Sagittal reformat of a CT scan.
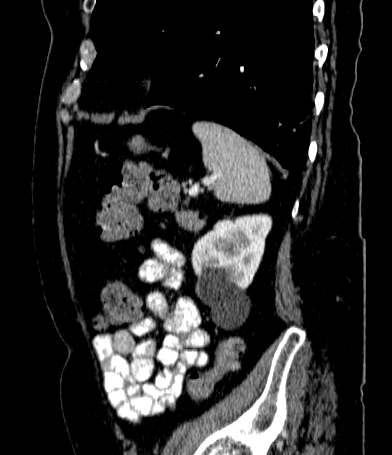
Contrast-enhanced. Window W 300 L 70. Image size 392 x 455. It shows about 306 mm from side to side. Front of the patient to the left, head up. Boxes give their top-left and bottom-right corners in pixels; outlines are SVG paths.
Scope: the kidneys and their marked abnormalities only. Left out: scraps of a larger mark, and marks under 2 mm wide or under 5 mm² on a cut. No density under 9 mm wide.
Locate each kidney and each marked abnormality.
Left kidney tissue: outline M260 214L269 215L272 217V228L269 232L267 240L265 241L264 253L260 265L246 293L238 287L224 269L206 267L203 271L202 276L197 280L195 270L191 261L192 250L197 240L211 230L215 223L220 219H234L236 217H239L240 215Z.
Lesion of the left kidney, lower pole, 54 x 34 mm, outline M204 267H216L218 269H226L229 275L232 277V279L240 288H242L251 300L248 317L245 320L246 322L243 323L236 330H223L216 326L211 314L212 309L201 299L197 291V283L202 275Z; attenuation near 10 HU, near water density, hypodense to the adjacent parenchyma (120 HU).